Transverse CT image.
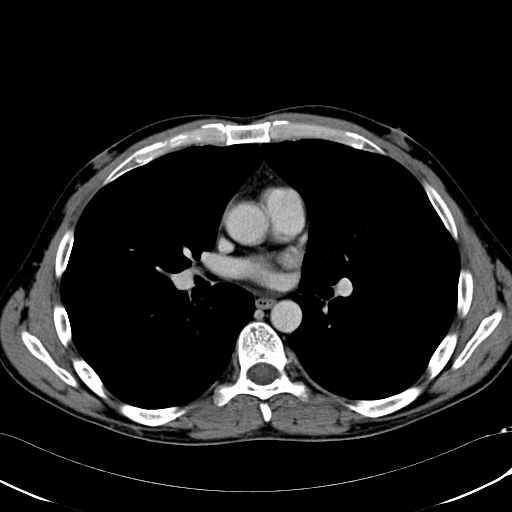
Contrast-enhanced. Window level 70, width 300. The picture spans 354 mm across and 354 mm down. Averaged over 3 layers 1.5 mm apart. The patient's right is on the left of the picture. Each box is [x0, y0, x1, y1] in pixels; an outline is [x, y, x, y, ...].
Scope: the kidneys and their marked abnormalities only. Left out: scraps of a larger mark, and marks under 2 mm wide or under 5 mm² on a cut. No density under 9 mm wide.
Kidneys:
No kidney is on this slice, which lies about 15 cm above the level of the kidneys.